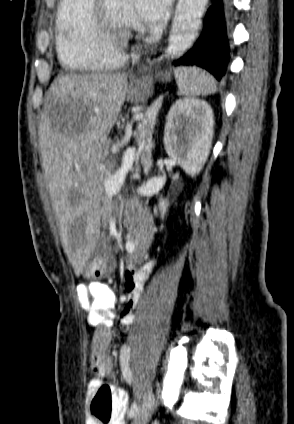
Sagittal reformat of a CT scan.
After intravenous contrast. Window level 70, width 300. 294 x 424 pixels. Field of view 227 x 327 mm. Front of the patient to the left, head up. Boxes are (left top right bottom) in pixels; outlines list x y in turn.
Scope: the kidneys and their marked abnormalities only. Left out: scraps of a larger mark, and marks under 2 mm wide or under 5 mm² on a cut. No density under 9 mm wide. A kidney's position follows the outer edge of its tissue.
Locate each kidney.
Left kidney tissue: outline (182 97 198 97 205 101 212 109 213 132 211 143 208 147 207 157 199 173 188 173 180 167 166 150 165 127 167 125 169 118 170 109).
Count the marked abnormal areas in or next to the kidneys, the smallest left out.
None.
The left kidney shows no marked focal abnormality here.